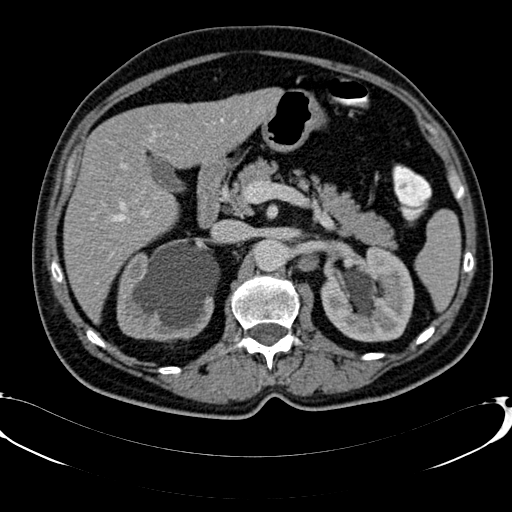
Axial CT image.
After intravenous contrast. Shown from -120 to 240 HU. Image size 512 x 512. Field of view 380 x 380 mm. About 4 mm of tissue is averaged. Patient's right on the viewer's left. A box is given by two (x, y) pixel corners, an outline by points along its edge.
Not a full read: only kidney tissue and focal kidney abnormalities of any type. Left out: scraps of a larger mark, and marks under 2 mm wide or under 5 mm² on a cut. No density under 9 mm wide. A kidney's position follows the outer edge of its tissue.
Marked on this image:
Right kidney tissue: outline (138, 254) (145, 254) (147, 256) (148, 265) (147, 271) (143, 279) (137, 285) (134, 292) (135, 299) (147, 313) (157, 314) (162, 323) (168, 328) (181, 329) (190, 326) (200, 315) (202, 308) (205, 305) (209, 297) (210, 300) (213, 300) (213, 312) (209, 320) (206, 325) (193, 337) (173, 341) (141, 340) (127, 335) (119, 327) (116, 313) (118, 307) (119, 287) (121, 284) (122, 275) (127, 264). Left kidney tissue: outline (372, 247) (381, 248) (385, 251) (391, 252) (393, 255) (395, 255) (398, 259) (402, 261) (406, 265) (408, 273) (411, 276) (412, 285) (414, 286) (415, 299) (410, 321) (408, 322) (408, 325) (404, 333) (396, 340) (376, 342) (354, 340) (353, 338) (348, 337) (339, 329) (337, 329) (327, 318) (325, 310) (323, 309) (321, 294) (323, 284) (327, 279) (330, 279) (335, 276) (336, 278) (341, 280) (341, 285) (344, 288) (346, 295) (348, 296) (349, 305) (352, 307) (353, 312) (355, 314) (370, 315) (375, 310) (376, 299) (380, 298) (384, 294) (384, 289) (378, 280) (373, 280) (366, 272) (366, 268) (368, 267) (368, 266) (366, 265) (366, 252) (369, 248).
No focal lesion is recorded in either kidney on this cut.